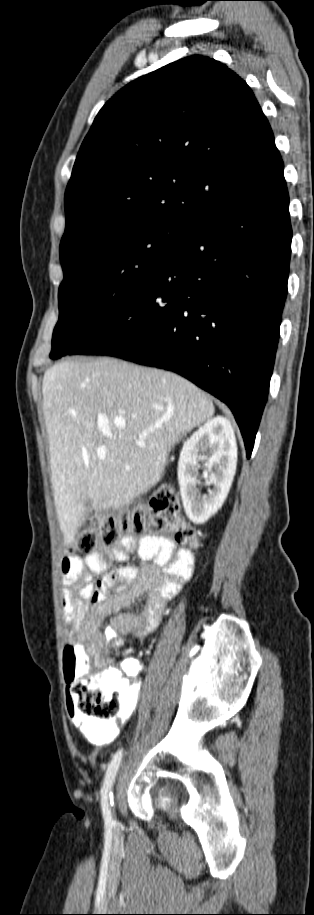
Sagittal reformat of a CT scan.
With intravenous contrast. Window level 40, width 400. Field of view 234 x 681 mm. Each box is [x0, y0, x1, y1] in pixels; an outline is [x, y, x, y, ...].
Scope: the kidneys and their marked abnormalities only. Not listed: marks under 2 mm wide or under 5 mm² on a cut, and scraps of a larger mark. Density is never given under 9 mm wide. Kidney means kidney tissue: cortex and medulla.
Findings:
Right kidney tissue: [176, 414, 240, 528].
No abnormality is recorded in the right kidney on this cut.